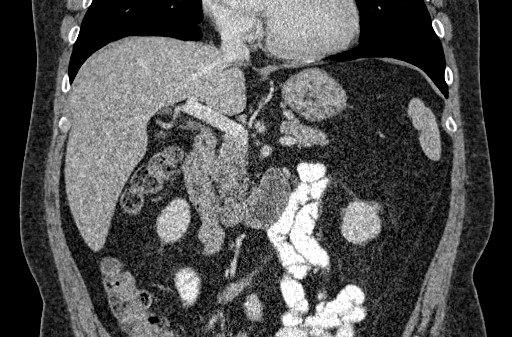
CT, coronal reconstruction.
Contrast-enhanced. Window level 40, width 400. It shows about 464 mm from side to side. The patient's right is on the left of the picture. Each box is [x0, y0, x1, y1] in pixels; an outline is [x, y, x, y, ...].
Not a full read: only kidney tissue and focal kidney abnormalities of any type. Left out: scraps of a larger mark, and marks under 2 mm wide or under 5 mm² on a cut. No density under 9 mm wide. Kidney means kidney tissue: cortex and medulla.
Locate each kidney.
Right kidney tissue: [155, 197, 193, 245]. Left kidney tissue: [338, 198, 384, 246].
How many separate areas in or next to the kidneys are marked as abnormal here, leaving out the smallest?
None.
No abnormality is recorded in either kidney on this cut.